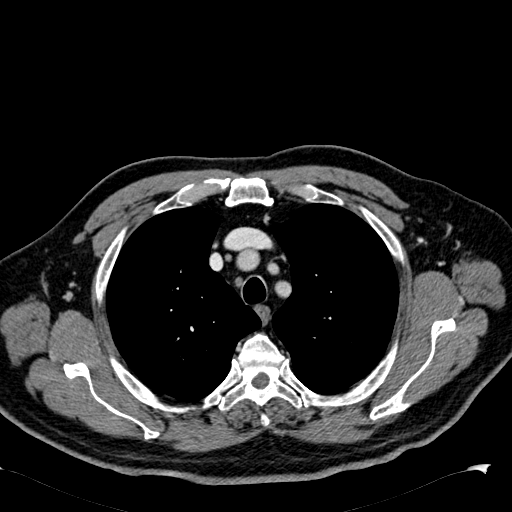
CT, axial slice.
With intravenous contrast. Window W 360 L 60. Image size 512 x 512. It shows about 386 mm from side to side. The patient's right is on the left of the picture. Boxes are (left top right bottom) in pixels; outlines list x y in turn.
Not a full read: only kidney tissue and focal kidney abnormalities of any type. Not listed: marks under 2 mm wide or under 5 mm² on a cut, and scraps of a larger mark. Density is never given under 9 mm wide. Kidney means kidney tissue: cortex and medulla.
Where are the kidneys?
The slice lies above the level of the kidney, by roughly 26 cm; no kidney tissue is cut.
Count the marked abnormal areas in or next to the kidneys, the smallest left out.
None.